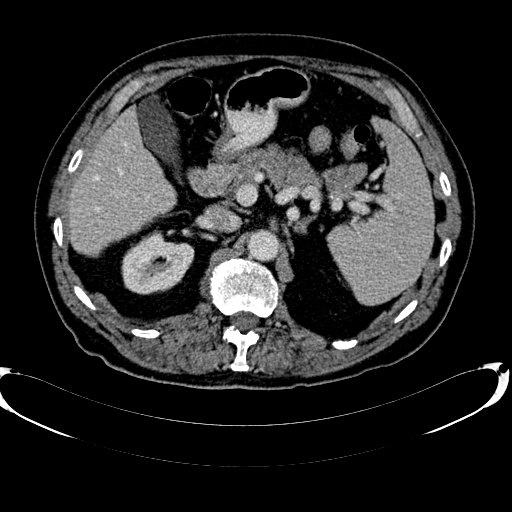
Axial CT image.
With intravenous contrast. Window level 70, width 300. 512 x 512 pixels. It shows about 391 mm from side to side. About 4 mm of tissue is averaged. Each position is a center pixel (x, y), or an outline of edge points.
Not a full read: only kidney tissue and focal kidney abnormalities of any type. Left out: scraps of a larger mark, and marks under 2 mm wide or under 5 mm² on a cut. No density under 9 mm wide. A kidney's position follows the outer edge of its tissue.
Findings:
Right kidney tissue: outline (155, 232) (160, 232) (162, 234) (162, 237) (164, 238) (165, 242) (170, 242) (171, 244) (178, 245) (189, 245) (194, 250) (194, 258) (192, 259) (190, 266) (187, 269) (183, 278) (173, 287) (151, 293) (139, 293) (131, 291) (124, 284) (122, 271) (124, 255) (132, 247) (138, 244) (143, 238) (150, 236) (152, 233), cut through its upper pole. The left kidney ends at about this level.
No focal lesion is recorded in the right kidney on this cut.